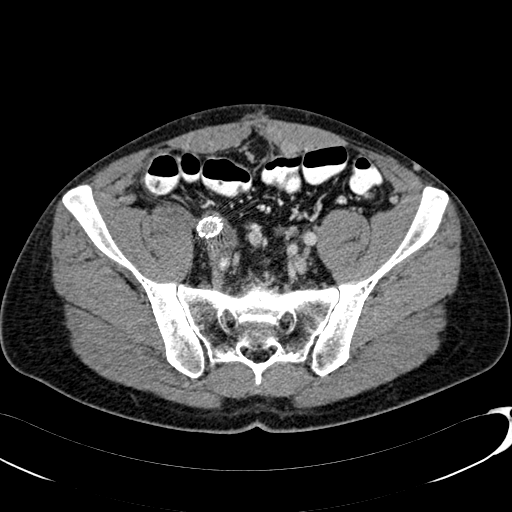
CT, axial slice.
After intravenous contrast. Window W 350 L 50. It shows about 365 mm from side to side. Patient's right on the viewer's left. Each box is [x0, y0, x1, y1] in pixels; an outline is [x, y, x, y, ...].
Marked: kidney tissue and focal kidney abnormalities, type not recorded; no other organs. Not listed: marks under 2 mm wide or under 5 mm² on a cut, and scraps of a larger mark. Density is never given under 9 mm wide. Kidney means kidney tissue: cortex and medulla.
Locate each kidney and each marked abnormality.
No kidney is on this slice, which lies about 10 cm below the level of the kidneys.